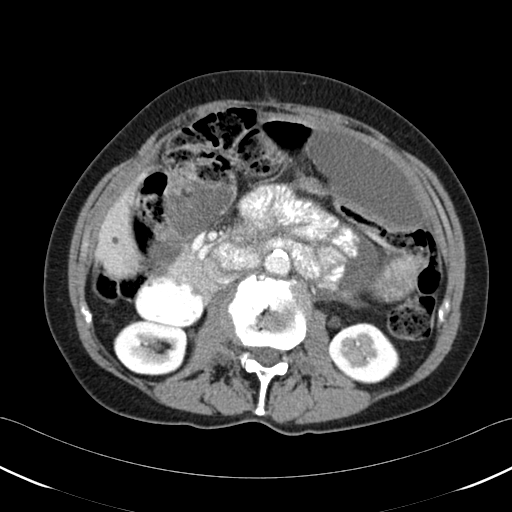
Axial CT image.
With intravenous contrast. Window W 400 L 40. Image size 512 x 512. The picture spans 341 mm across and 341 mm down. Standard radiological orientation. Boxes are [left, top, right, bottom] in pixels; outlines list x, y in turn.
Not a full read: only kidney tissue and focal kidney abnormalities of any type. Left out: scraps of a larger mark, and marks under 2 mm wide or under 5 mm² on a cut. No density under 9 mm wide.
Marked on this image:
Right kidney [113, 320, 188, 376]. Left kidney tissue: [327, 322, 400, 385], cut through its lower pole.
No abnormality is recorded in either kidney on this cut.